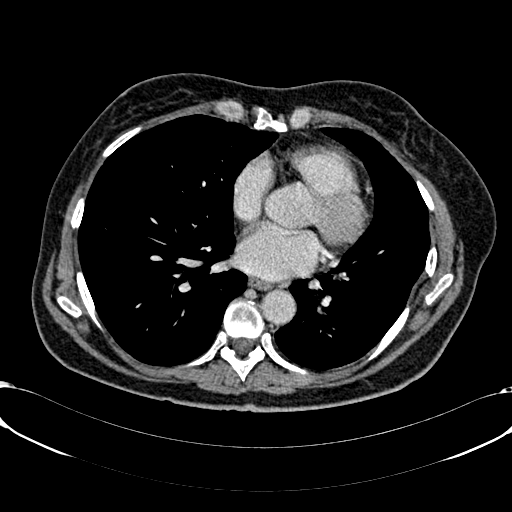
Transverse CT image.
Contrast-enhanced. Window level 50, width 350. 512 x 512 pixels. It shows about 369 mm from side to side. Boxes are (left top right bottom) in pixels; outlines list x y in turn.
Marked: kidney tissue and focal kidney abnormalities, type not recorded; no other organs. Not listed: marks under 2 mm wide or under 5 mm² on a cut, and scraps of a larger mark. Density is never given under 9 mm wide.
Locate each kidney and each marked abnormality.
This slice is roughly 10 cm above the level of the kidneys and shows no kidney.